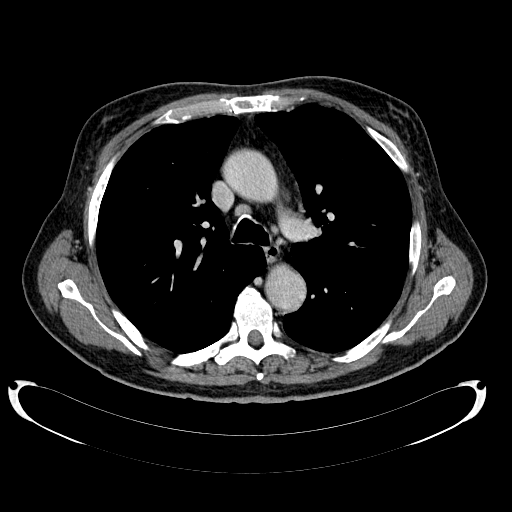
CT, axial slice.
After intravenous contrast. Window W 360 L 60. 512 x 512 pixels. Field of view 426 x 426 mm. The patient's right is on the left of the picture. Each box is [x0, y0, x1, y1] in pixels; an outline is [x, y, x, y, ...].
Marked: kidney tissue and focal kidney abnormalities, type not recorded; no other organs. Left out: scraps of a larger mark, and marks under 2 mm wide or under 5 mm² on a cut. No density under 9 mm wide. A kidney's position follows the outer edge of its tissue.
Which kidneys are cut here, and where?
This slice is roughly 17 cm above the level of the kidneys and shows no kidney.
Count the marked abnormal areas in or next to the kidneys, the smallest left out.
None.